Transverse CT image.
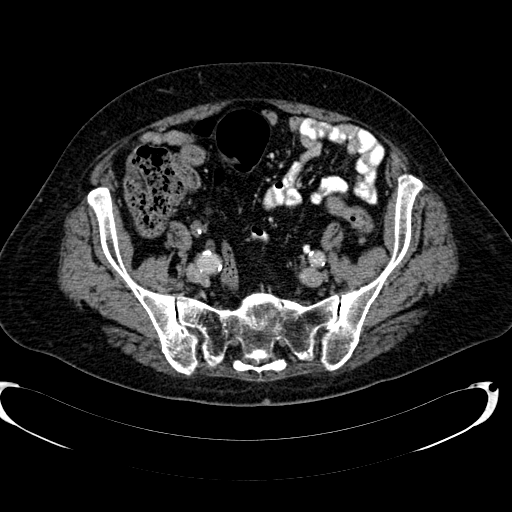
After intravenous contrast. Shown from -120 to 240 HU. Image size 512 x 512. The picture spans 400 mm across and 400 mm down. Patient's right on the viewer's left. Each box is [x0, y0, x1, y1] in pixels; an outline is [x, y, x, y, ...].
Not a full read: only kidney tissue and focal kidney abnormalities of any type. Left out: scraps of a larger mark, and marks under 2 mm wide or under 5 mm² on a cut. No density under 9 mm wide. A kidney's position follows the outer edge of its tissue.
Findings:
The slice lies below the level of the kidneys, by roughly 5 cm; no kidney tissue is cut.